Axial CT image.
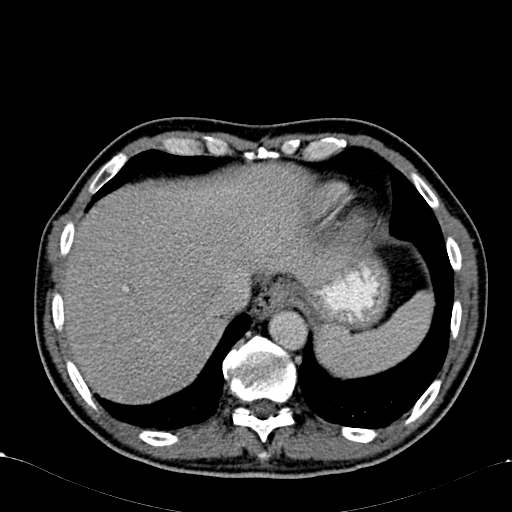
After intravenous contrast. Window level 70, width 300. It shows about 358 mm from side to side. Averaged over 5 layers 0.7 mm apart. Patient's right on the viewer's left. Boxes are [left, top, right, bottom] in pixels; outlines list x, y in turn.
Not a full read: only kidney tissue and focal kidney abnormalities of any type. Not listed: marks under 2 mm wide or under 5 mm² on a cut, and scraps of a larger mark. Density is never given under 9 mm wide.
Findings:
No kidney is on this slice, which lies roughly 5 cm above the level of the kidney.